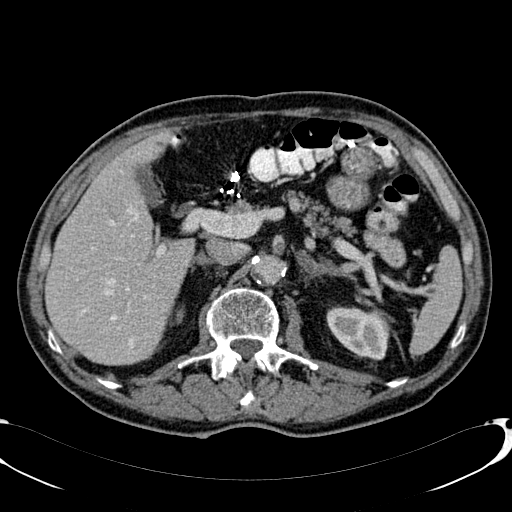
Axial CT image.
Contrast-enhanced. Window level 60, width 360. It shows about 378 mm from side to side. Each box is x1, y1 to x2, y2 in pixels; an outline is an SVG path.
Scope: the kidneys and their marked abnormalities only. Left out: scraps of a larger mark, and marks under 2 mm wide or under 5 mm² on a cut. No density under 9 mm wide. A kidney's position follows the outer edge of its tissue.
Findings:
Right kidney x1=171 y1=301 x2=188 y2=326. Left kidney tissue: x1=324 y1=304 x2=392 y2=362, at the level of its upper third.
No lesion is recorded in either kidney on this cut.